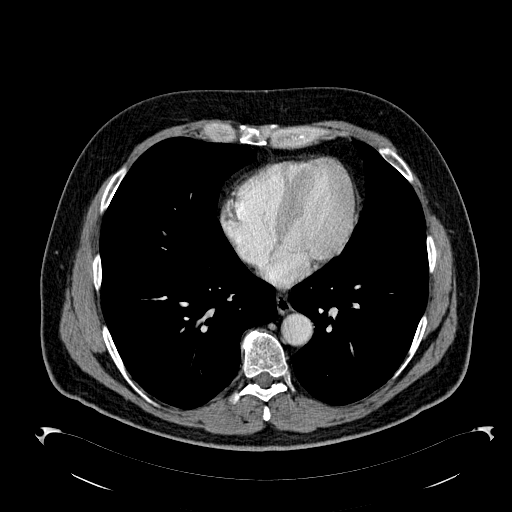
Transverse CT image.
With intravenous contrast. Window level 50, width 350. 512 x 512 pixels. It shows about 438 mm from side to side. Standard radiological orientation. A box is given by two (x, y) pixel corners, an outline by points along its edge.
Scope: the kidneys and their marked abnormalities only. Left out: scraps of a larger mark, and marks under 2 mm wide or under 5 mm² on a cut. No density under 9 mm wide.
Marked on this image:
No kidney is on this slice, which lies about 11 cm above the level of the kidneys.